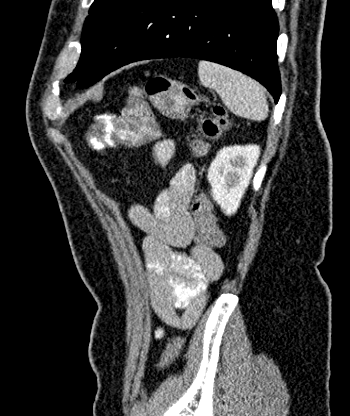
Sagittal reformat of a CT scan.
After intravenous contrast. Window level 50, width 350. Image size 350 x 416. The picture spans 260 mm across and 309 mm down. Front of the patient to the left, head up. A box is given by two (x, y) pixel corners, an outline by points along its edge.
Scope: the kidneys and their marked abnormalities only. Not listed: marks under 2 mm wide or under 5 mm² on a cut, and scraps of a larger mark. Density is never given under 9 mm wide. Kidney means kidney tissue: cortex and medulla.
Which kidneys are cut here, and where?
The left renal parenchyma is at (207, 144)-(261, 215).
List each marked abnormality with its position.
No focal lesion is recorded in the left kidney on this cut.